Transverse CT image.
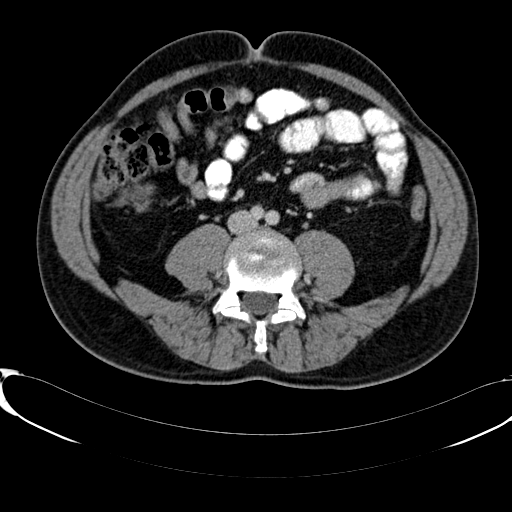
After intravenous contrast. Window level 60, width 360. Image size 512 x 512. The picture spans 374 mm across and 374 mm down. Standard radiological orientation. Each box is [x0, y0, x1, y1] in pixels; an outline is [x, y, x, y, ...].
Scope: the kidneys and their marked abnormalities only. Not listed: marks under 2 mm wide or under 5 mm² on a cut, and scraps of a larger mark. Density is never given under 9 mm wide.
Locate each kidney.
This slice is about 3 cm below the level of the kidneys and shows no kidney.
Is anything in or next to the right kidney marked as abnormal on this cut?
No.
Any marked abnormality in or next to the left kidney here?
No.